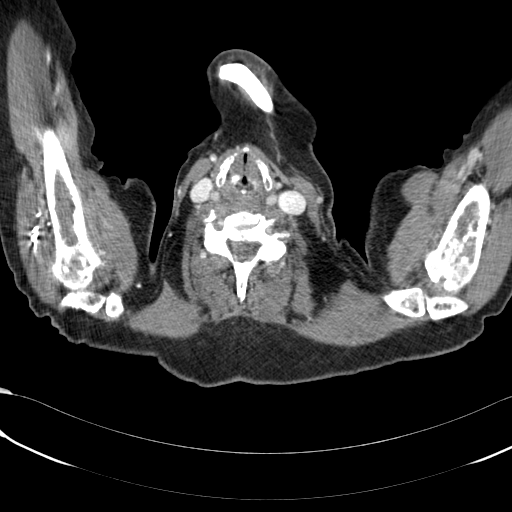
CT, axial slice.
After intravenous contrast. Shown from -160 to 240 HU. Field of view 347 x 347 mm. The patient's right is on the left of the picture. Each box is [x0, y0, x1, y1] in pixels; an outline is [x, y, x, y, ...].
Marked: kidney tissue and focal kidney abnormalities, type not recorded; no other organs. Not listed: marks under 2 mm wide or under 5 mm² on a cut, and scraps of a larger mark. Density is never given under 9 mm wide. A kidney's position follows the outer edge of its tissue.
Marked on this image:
The slice lies above the level of the kidneys, by roughly 25 cm; no kidney tissue is cut.